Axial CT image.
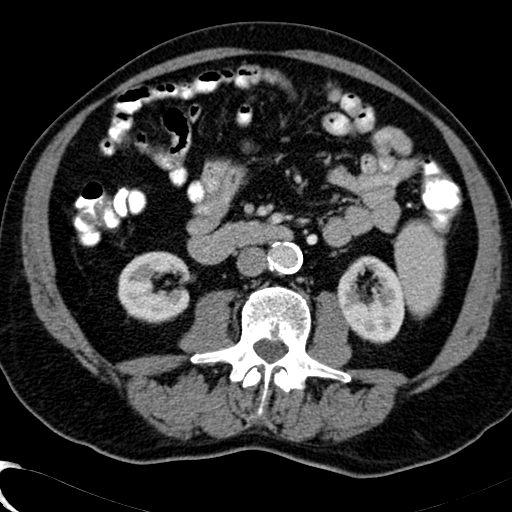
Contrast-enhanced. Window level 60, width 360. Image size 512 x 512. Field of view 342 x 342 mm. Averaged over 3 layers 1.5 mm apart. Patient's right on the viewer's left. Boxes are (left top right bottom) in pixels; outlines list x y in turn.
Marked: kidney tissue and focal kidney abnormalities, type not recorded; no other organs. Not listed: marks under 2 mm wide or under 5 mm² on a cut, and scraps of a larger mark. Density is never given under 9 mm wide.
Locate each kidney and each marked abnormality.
The right renal parenchyma is at (116 250 192 325). The left renal parenchyma is at (335 254 406 345).
The right kidney shows no marked focal lesion here.